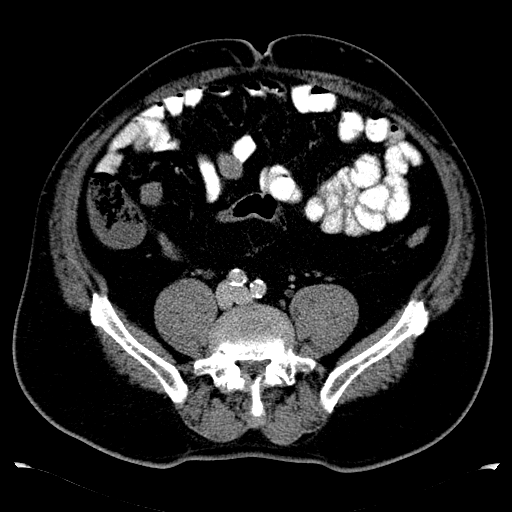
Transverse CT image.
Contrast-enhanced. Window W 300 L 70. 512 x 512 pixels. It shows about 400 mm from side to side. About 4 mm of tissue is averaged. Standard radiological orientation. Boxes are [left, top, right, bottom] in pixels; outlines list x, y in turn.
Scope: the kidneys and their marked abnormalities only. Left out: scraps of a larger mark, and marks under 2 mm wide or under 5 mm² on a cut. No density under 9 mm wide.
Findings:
This slice is about 4 cm below the level of the kidneys and shows no kidney.